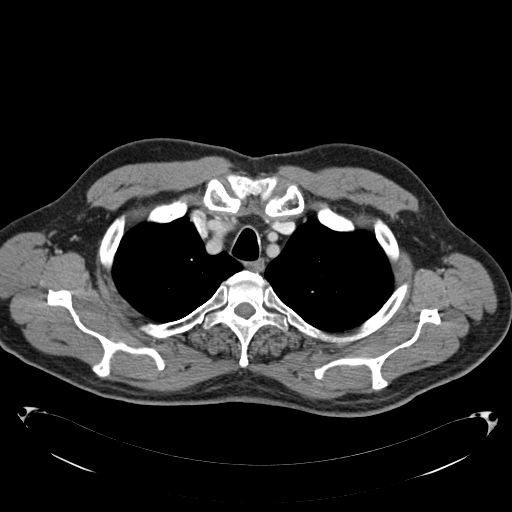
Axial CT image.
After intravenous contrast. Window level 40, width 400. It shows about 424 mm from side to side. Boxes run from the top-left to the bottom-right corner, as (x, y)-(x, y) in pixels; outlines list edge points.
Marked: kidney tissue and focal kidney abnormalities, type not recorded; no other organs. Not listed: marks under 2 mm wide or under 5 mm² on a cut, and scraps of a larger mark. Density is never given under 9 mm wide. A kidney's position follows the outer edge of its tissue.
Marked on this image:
No kidney is on this slice, which lies roughly 24 cm above the level of the kidney.